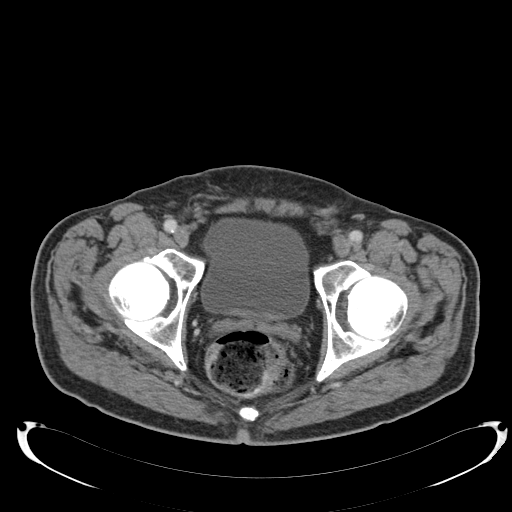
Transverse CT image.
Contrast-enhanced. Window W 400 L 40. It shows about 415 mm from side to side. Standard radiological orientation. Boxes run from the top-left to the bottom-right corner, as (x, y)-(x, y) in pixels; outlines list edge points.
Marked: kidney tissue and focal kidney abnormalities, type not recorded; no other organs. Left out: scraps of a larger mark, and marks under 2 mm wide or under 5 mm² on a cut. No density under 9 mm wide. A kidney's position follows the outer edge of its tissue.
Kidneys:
This slice is about 16 cm below the level of the kidneys and shows no kidney.